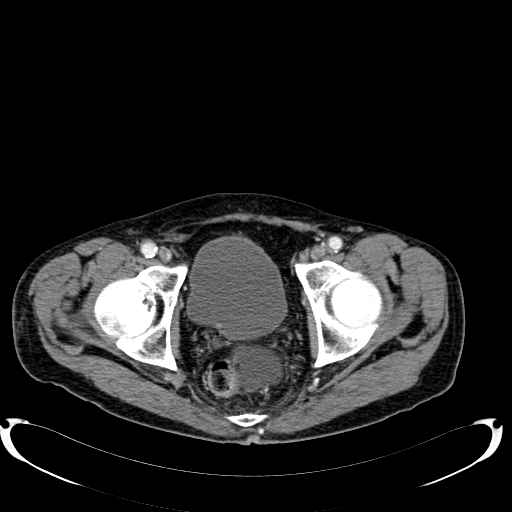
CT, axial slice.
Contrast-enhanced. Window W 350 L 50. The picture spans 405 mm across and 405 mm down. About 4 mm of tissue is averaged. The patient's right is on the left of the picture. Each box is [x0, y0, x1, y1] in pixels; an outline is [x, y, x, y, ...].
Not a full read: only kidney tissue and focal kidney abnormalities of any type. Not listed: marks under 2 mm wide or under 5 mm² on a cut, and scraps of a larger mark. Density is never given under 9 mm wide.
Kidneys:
The slice lies below the level of the kidney, by roughly 14 cm; no kidney tissue is cut.